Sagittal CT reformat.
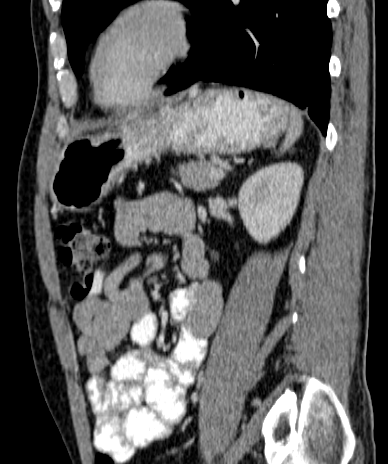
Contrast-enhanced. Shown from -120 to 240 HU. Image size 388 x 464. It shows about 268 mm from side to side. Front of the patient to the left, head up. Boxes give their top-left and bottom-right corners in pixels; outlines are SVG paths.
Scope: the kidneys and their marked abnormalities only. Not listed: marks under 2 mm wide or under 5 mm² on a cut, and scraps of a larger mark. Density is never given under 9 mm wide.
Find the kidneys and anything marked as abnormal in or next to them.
Left kidney tissue: x1=236 y1=161 x2=305 y2=243.
No focal abnormality is recorded in the left kidney on this cut.